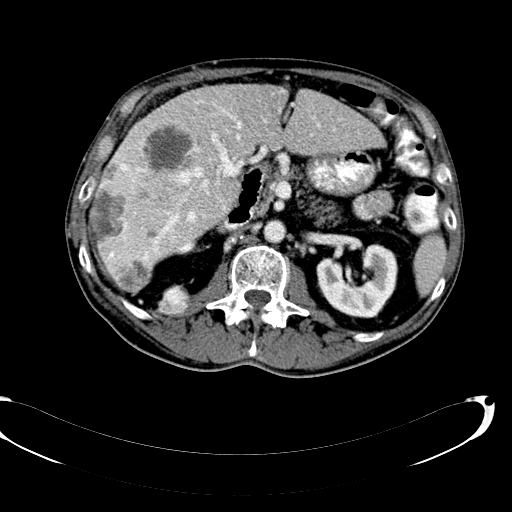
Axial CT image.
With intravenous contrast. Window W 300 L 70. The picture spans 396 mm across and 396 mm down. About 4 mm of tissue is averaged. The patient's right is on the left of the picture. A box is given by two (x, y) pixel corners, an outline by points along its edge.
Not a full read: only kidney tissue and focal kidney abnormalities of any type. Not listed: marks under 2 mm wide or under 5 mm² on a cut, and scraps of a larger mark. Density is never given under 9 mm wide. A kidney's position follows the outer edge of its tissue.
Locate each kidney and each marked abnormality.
The right renal fossa holds no kidney. Left kidney (315, 242)-(399, 319), at the level of its interpolar region.
No focal lesion is recorded in the left kidney on this cut.